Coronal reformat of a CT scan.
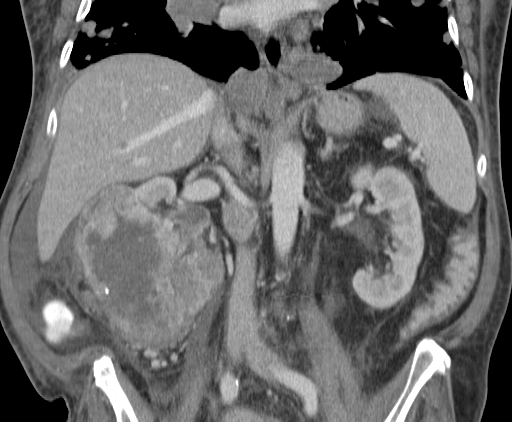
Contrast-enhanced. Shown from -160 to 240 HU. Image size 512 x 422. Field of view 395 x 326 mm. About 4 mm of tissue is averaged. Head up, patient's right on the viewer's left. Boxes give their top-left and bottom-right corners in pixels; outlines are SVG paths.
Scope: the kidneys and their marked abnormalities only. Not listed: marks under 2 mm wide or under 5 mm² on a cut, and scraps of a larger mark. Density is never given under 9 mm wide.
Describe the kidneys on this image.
Right kidney tissue: in two parts, outline M158 176H169L173 179L176 187V193L173 197L169 199L161 200L156 204H150V202L146 198H140L134 195L133 191L134 190L139 188L145 182L150 180L153 177Z and x1=182 y1=239 x2=214 y2=251. The left renal parenchyma is at x1=349 y1=164 x2=426 y2=312.
| Finding | Site and notes | Size | Density | Location |
|---|---|---|---|---|
| focal abnormality, right kidney | - | 136 x 118 mm | mean about 45 HU, hypodense to the adjacent parenchyma (75 HU) | outline M111 183H123L128 187H131L136 196L141 198H147L150 201V203L153 206H150L148 208L150 212L163 218H171L175 227L173 229V232L177 235L185 236L183 241L187 247H206L214 251L226 263V268L222 272L223 278L221 281L219 290L221 295L208 303L205 309L214 317H212L207 324L196 327L183 342L174 348H164L162 350H137L134 347L137 345L135 344H129L126 340L119 338L117 336V331L110 330L112 326L109 324L108 319L106 317H97L94 311H91L85 306L78 305L81 299L79 294L87 287L84 284L85 277L82 274L81 267L83 266L77 264L80 260L73 254V242L75 240L73 235L77 232L75 227L81 220L80 216L86 207V204L93 202V198L101 189Z |
No focal abnormality is marked in the left kidney on this image.